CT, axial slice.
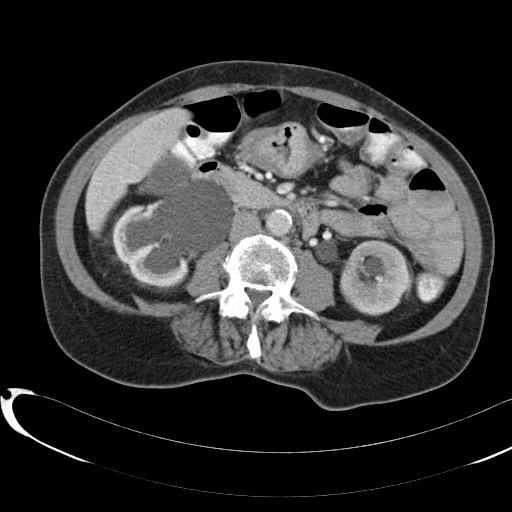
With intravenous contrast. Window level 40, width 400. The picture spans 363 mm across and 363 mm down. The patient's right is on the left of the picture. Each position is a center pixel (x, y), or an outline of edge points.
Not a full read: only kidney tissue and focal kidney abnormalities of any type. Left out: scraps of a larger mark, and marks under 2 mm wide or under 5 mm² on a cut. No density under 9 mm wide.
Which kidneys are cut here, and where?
Right kidney tissue: outline (142, 206) (147, 209) (144, 210) (144, 212) (142, 213) (143, 213) (137, 220) (129, 225) (129, 232) (127, 236) (128, 242) (133, 247) (140, 245) (158, 245) (151, 255) (147, 257) (146, 262) (151, 269) (159, 272) (165, 272) (174, 269) (179, 262) (179, 258) (185, 258) (188, 261) (186, 277) (174, 287) (160, 288) (141, 283) (133, 277) (129, 263) (124, 260) (115, 249) (115, 246) (113, 244) (113, 236) (115, 227) (120, 216) (128, 209). Left kidney tissue: outline (365, 241) (385, 241) (387, 244) (394, 245) (402, 252) (403, 256) (406, 258) (410, 274) (412, 275) (412, 285) (410, 286) (409, 291) (402, 297) (399, 305) (394, 309) (390, 310) (389, 312) (383, 313) (382, 315) (367, 315) (366, 313) (360, 312) (347, 302) (344, 298) (343, 293) (341, 292) (341, 275) (343, 274) (344, 269) (347, 266) (347, 262) (351, 256) (351, 252) (358, 245) (364, 243).
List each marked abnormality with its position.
No focal abnormality is marked in either kidney on this image.